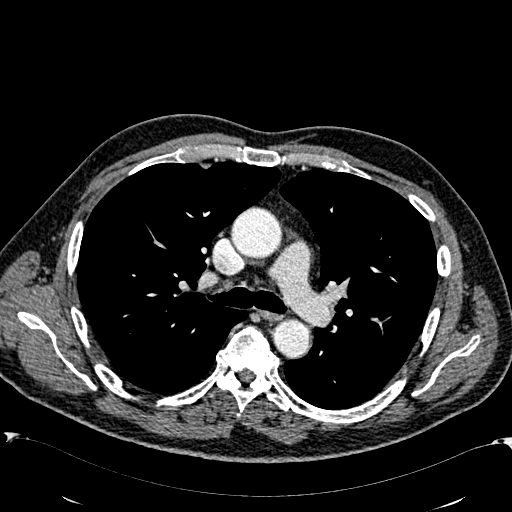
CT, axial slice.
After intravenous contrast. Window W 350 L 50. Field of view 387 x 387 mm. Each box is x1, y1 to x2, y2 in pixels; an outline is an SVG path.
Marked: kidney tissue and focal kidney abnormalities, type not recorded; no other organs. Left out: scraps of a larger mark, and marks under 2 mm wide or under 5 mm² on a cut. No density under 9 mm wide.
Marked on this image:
No kidney is on this slice, which lies about 15 cm above the level of the kidneys.